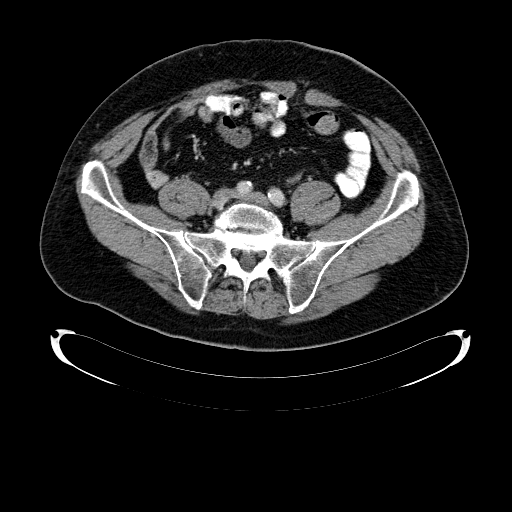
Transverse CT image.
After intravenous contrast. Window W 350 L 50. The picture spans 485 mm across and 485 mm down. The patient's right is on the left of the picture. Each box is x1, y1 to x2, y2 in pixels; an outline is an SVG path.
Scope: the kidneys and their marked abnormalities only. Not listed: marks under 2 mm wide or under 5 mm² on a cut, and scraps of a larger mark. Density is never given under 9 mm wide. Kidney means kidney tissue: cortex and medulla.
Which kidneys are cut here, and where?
No kidney is on this slice, which lies about 6 cm below the level of the kidneys.
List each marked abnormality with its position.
None.